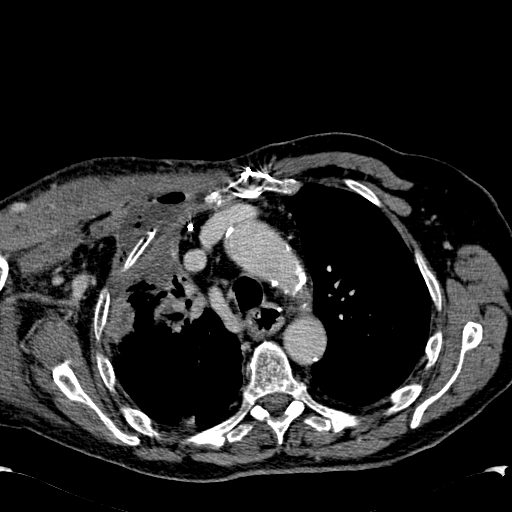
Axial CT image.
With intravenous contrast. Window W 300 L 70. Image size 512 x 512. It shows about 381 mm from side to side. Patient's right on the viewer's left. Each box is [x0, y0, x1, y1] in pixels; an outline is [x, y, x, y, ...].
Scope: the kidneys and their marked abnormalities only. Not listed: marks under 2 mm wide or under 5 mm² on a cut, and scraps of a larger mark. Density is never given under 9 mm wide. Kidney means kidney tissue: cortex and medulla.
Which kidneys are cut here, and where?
The slice lies above the level of the kidneys, by about 18 cm; no kidney tissue is cut.
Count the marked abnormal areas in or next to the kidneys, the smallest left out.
None.